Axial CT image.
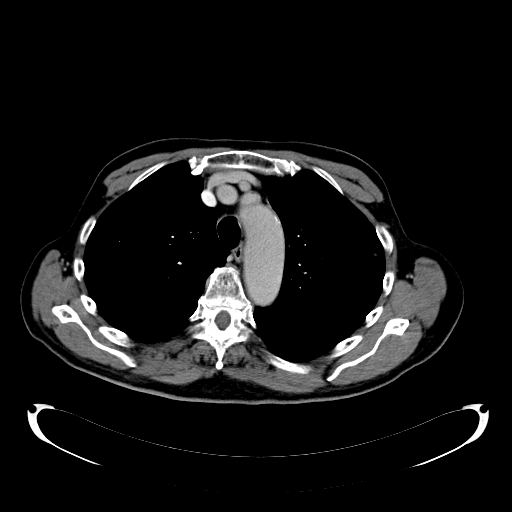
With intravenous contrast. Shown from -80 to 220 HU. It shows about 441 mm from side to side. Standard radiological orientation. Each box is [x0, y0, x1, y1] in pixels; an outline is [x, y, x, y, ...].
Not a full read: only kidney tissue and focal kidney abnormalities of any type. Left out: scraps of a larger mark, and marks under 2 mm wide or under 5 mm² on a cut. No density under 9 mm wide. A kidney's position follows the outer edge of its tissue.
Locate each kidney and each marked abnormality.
The slice lies above the level of the kidneys, by roughly 19 cm; no kidney tissue is cut.